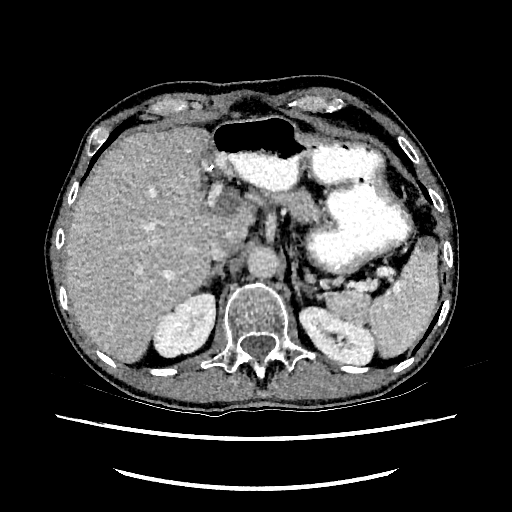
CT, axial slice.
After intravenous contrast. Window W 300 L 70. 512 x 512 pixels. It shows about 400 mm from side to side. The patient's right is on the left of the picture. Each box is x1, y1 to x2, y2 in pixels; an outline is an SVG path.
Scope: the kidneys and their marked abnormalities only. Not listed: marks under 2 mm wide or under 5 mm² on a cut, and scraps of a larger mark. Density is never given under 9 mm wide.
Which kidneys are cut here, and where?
Right kidney x1=153 y1=292 x2=218 y2=359, cut through its upper third. The left renal parenchyma is at x1=297 y1=307 x2=377 y2=367, at the level of its upper third.
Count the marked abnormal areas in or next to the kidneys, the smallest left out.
None.
No abnormality is recorded in either kidney on this cut.